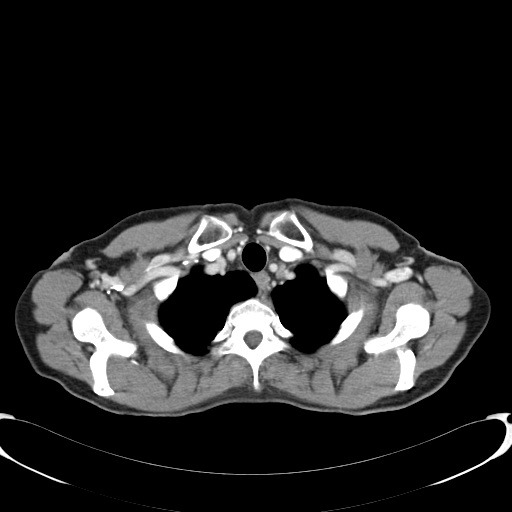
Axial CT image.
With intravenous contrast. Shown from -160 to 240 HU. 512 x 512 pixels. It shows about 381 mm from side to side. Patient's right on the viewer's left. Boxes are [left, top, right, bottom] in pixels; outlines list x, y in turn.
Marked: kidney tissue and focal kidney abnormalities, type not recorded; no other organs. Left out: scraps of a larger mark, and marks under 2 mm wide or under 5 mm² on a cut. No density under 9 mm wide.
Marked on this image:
No kidney is on this slice, which lies roughly 26 cm above the level of the kidneys.